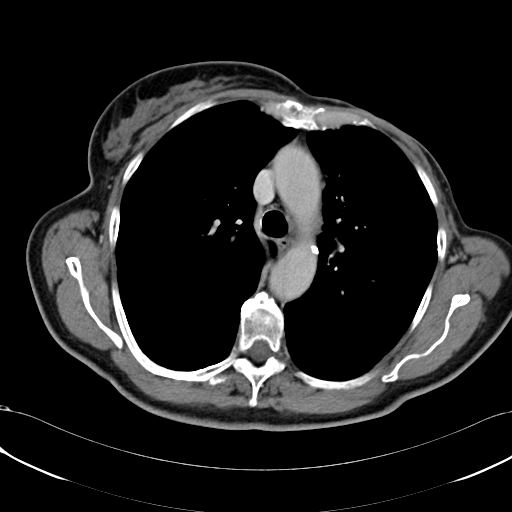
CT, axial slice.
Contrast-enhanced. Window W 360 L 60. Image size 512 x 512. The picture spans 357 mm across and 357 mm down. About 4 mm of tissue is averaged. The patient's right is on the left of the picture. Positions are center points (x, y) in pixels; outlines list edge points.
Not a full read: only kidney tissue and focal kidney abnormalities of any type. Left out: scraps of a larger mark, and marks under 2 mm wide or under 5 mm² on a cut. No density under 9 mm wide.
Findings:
This slice is roughly 20 cm above the level of the kidneys and shows no kidney.